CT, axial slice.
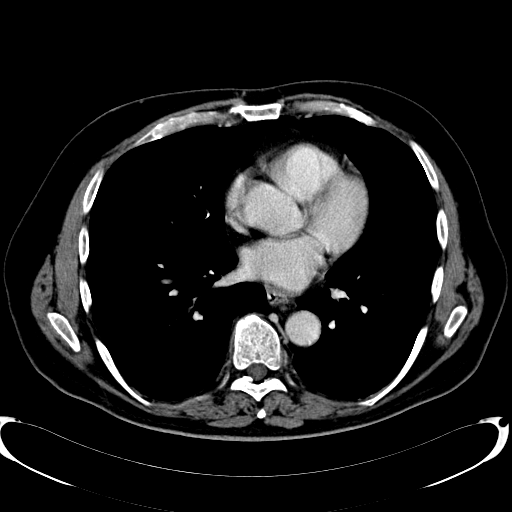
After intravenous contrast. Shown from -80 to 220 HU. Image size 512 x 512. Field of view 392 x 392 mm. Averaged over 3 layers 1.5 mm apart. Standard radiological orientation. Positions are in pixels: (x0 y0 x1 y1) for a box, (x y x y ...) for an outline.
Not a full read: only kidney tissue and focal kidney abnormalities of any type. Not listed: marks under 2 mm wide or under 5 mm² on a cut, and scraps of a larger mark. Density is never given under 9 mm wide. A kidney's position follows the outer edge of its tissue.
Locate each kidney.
This slice is about 11 cm above the level of the kidneys and shows no kidney.
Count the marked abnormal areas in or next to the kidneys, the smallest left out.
None.